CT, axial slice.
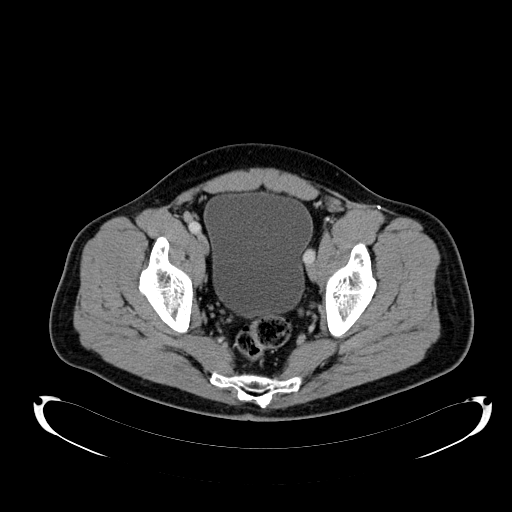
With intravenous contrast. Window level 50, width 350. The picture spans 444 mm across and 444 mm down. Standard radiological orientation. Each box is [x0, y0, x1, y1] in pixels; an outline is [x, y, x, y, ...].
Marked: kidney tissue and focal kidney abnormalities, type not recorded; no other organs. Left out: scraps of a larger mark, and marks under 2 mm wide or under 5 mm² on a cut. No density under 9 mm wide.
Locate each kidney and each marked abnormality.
No kidney is on this slice, which lies roughly 13 cm below the level of the kidneys.